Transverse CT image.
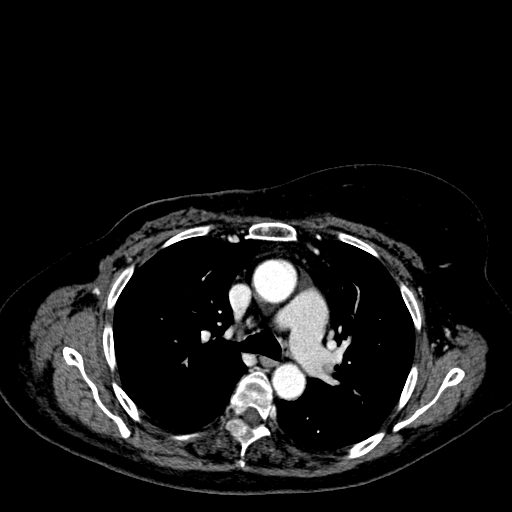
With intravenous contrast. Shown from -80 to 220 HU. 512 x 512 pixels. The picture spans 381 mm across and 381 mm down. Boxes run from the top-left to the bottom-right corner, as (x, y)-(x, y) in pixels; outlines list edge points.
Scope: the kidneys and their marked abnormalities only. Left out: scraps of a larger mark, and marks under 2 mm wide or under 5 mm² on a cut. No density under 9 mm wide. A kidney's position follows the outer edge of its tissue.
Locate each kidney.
This slice is about 13 cm above the level of the kidneys and shows no kidney.
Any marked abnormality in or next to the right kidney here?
No.
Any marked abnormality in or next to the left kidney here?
No.